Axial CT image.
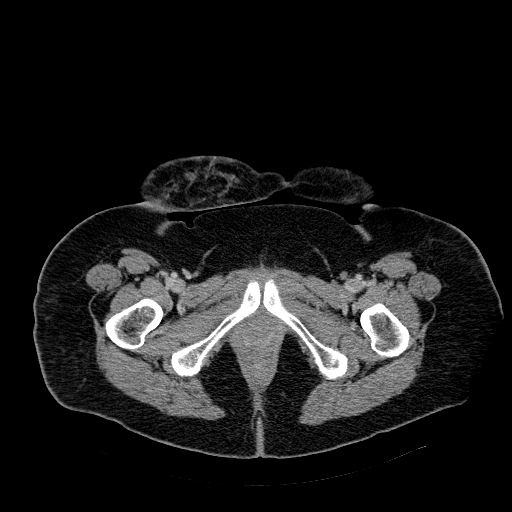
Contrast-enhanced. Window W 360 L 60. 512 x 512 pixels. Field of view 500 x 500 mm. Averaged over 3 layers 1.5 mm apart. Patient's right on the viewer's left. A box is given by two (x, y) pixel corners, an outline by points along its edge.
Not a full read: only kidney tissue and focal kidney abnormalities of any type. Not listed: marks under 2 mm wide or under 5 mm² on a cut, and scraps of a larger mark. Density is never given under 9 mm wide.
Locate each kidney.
The slice lies below the level of the kidneys, by about 26 cm; no kidney tissue is cut.
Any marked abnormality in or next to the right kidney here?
No.
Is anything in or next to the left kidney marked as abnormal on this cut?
No.